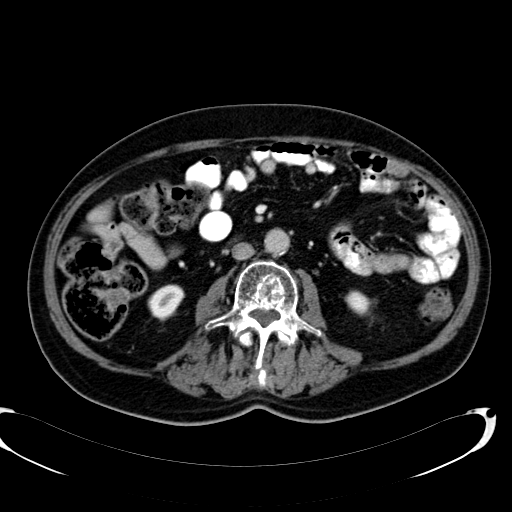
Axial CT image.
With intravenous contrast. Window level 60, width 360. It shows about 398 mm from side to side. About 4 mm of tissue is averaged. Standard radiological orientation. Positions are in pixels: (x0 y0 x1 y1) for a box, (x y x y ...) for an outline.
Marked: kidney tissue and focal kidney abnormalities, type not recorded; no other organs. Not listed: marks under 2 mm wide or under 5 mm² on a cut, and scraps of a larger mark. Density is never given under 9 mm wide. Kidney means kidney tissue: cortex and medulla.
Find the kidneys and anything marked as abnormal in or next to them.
Right kidney tissue: (147 284 186 321), at the level of its lower pole. The left renal parenchyma is at (345 289 370 315); the slice crosses its lower pole.
No focal abnormality is marked in either kidney on this image.